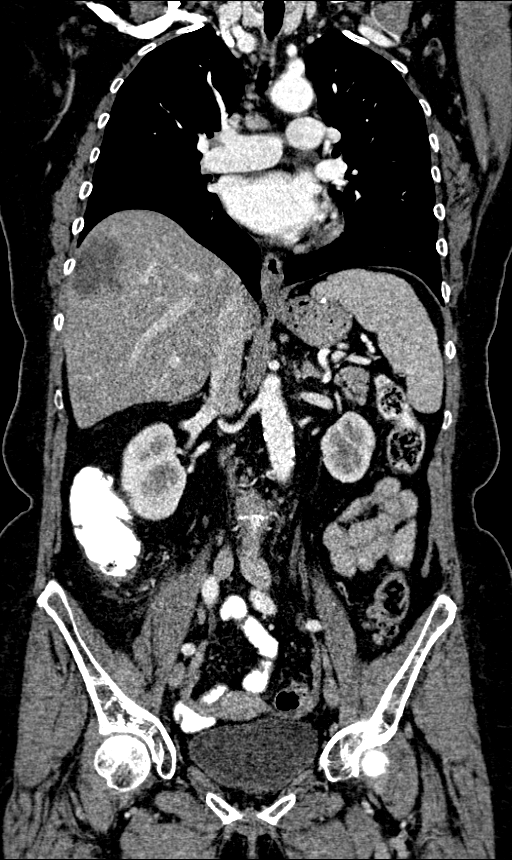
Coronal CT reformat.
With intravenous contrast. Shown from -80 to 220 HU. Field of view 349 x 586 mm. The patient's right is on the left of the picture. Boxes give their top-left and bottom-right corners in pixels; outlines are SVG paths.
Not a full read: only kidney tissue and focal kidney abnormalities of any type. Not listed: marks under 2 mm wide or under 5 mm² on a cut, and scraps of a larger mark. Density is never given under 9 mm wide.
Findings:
Right kidney tissue: x1=120 y1=421 x2=189 y2=523. The left renal parenchyma is at x1=319 y1=410 x2=378 y2=486.
No focal abnormality is marked in either kidney on this image.